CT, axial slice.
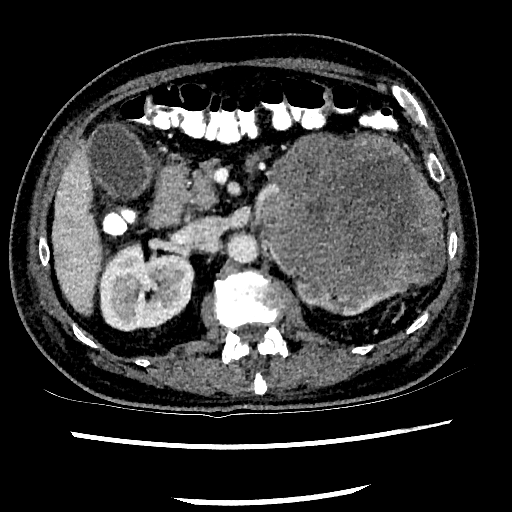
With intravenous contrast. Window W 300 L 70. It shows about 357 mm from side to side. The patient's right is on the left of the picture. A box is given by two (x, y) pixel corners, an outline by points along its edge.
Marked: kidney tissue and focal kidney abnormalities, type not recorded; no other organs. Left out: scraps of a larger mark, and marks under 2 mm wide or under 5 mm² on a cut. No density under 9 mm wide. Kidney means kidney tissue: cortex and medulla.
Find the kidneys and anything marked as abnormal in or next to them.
The right renal parenchyma is at (100, 243)-(196, 332). Left kidney tissue: outline (292, 280) (295, 280) (305, 290) (316, 295) (323, 298) (346, 303) (358, 303) (366, 300) (376, 299) (383, 293) (388, 292) (396, 293) (386, 300) (380, 301) (379, 301) (382, 302) (374, 306) (373, 308) (370, 308) (354, 316) (342, 316) (337, 314) (330, 314) (325, 310) (299, 297) (291, 281).
[{"finding": "lesion", "kidney": "left", "size": "141 mm", "density": "mean about 45 HU, lower than the kidney tissue beside it (about 90 HU)", "location": "outline (360, 134) (387, 135) (387, 139) (390, 139) (395, 142) (409, 155) (426, 188) (437, 200) (438, 200) (440, 197) (442, 233) (446, 249) (446, 263) (443, 274) (442, 272) (441, 276) (436, 280) (413, 285) (403, 291) (384, 293) (377, 299) (367, 300) (359, 303) (345, 303) (322, 298) (304, 290) (294, 280) (283, 273) (272, 256) (265, 234) (260, 226) (259, 210) (264, 190) (268, 185) (267, 176) (270, 167) (280, 157) (287, 153) (297, 142) (311, 135) (353, 136)"}]
No lesion is recorded in the right kidney on this cut.